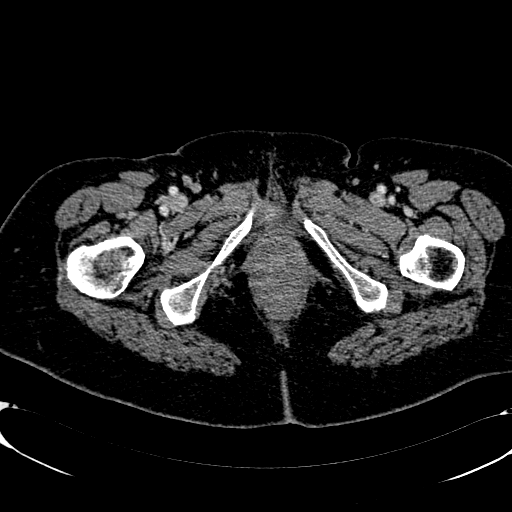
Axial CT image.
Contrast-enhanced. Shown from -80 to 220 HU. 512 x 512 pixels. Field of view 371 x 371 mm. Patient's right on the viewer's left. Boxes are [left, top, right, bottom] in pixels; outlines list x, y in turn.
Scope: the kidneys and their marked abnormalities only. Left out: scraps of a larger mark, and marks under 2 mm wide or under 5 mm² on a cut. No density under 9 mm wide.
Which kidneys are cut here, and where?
This slice is roughly 21 cm below the level of the kidneys and shows no kidney.
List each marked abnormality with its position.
None.